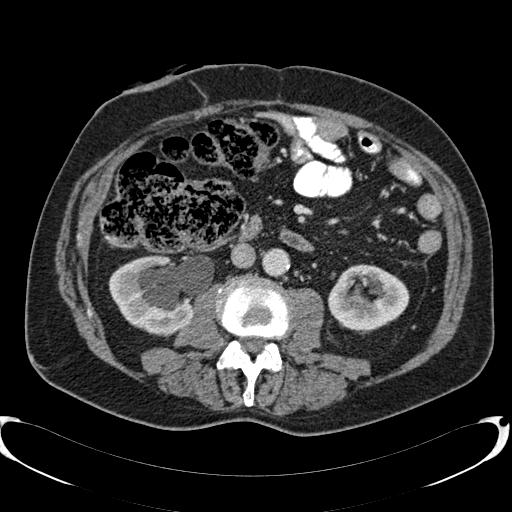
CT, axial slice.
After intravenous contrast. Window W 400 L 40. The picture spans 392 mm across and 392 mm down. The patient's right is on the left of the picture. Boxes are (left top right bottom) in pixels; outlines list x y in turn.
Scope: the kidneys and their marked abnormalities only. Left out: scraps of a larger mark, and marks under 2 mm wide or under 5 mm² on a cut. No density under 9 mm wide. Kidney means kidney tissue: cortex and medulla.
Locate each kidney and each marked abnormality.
Right kidney tissue: (108 254 195 338), cut through its mid portion. Left kidney tissue: (327 263 411 332).
No abnormality is recorded in either kidney on this cut.